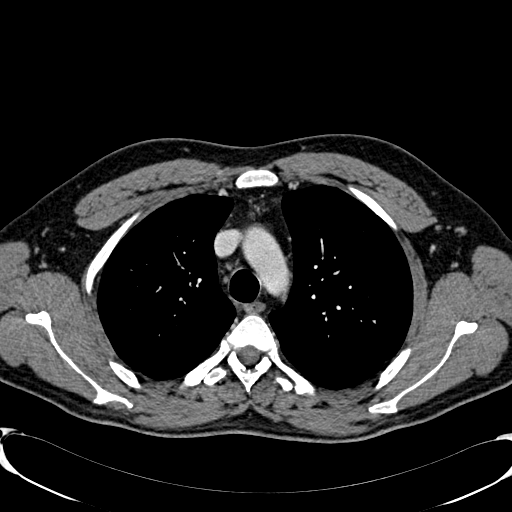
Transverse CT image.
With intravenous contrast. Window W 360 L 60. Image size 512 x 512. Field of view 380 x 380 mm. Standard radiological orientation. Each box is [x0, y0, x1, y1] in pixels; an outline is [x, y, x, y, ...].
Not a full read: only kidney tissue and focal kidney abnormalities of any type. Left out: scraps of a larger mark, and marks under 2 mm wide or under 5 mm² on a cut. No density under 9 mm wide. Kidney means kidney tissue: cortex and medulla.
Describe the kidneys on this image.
This slice is about 18 cm above the level of the kidneys and shows no kidney.